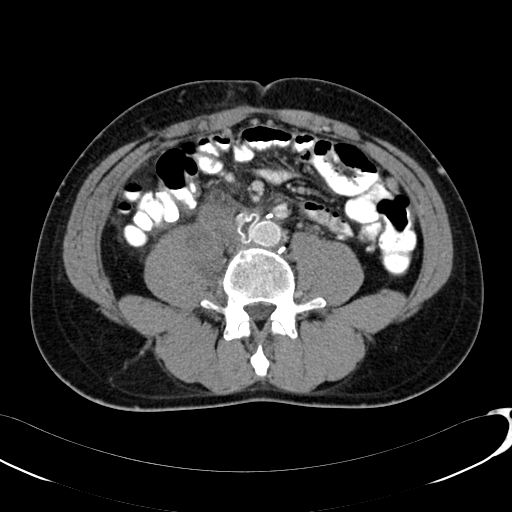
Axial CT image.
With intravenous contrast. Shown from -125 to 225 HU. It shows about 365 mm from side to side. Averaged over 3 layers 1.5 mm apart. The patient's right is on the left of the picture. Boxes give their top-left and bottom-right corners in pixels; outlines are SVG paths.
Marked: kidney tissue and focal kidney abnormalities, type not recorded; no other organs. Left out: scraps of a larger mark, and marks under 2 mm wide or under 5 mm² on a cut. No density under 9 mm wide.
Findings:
The slice lies below the level of the kidneys, by less than 3 cm; no kidney tissue is cut.